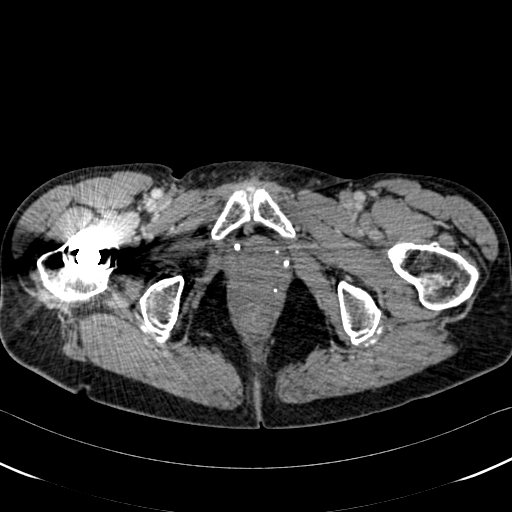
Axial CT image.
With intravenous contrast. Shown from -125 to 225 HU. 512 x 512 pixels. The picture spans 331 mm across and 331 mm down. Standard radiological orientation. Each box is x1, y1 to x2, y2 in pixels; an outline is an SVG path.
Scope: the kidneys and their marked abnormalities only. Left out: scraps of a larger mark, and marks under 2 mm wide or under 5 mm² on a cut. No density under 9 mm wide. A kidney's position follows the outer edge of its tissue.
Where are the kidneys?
This slice is about 14 cm below the level of the kidneys and shows no kidney.
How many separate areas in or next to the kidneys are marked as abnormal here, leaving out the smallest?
None.